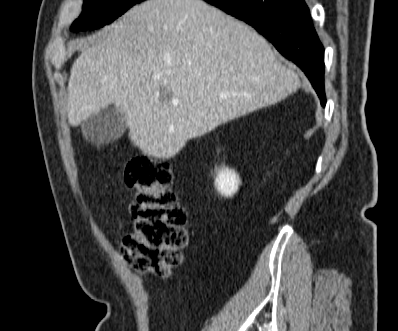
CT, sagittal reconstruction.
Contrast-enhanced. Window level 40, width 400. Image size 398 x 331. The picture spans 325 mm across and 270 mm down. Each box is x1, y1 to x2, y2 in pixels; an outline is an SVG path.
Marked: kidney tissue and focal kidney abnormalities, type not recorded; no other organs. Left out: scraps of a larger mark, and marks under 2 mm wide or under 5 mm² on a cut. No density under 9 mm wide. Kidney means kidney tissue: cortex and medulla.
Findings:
Right kidney tissue: outline M220 169H232L239 178V184L237 188V191L232 195H222L217 191V188L215 185V178Z.
No lesion is recorded in the right kidney on this cut.